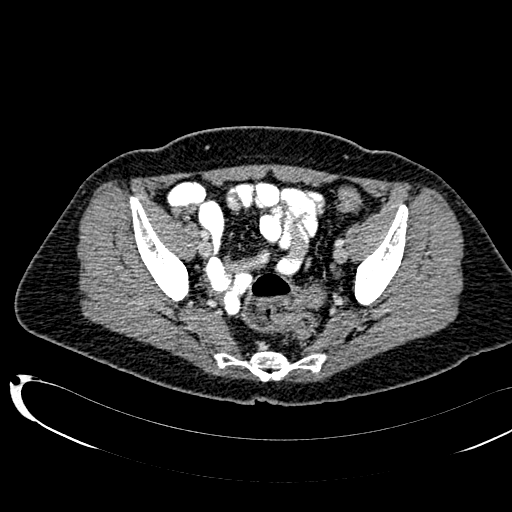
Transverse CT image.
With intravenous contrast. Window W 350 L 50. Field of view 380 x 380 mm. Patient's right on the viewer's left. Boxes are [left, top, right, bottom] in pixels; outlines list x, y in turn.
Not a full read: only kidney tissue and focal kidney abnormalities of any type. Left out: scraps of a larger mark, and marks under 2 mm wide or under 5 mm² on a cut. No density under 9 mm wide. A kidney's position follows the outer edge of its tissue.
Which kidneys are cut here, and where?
This slice is roughly 12 cm below the level of the kidneys and shows no kidney.
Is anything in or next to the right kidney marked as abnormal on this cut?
No.
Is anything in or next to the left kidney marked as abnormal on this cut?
No.